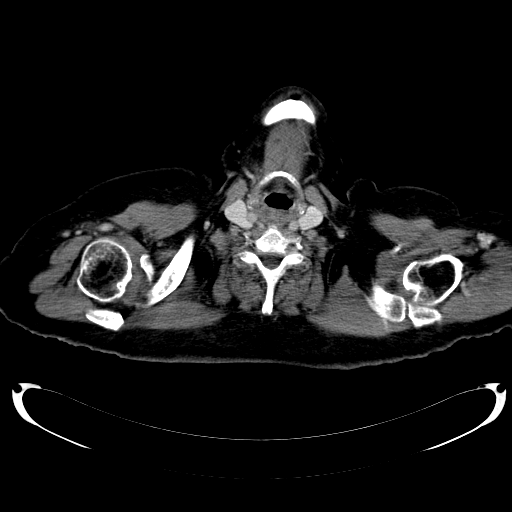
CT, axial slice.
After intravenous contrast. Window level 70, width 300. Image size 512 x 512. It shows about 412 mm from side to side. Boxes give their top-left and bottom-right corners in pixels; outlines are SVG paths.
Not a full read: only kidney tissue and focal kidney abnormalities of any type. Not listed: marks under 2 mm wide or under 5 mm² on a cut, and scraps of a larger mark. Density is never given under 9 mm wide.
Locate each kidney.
The slice lies above the level of the kidneys, by roughly 27 cm; no kidney tissue is cut.
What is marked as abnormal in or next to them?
None.